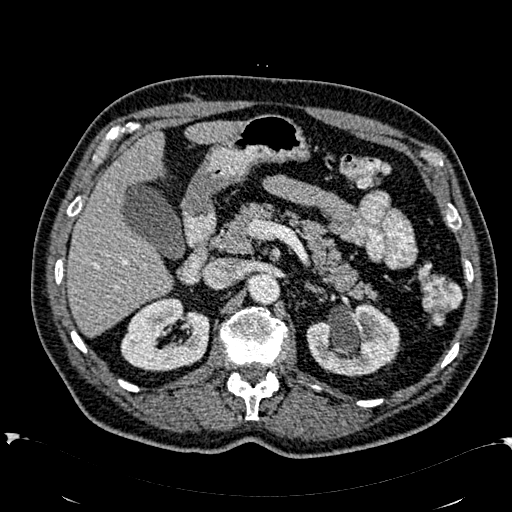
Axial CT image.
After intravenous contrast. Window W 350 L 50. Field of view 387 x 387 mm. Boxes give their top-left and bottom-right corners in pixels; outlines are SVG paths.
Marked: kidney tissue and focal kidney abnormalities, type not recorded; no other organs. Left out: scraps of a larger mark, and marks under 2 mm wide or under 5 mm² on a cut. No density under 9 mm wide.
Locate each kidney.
Right kidney x1=119 y1=297 x2=212 y2=374. Left kidney tissue: x1=306 y1=303 x2=400 y2=378.
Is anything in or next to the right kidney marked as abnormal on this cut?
No. No focal abnormality is marked in the right kidney on this image.
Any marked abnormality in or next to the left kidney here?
No. No focal abnormality is marked in the left kidney on this image.